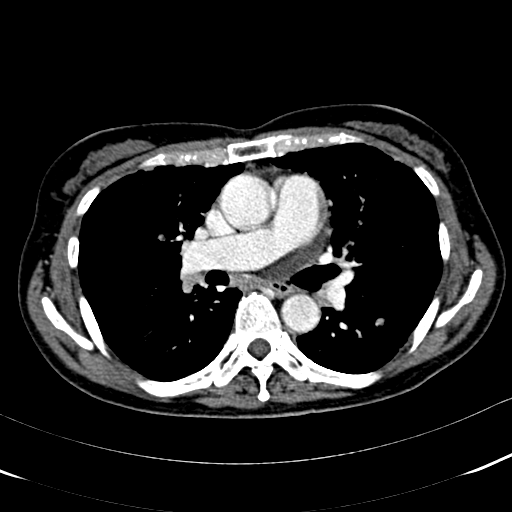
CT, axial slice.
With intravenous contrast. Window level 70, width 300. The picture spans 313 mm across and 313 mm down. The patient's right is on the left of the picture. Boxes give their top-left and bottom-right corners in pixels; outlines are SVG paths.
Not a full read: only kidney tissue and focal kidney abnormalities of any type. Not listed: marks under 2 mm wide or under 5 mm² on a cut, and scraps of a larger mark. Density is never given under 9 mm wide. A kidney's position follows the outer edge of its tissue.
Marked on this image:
This slice is roughly 12 cm above the level of the kidneys and shows no kidney.